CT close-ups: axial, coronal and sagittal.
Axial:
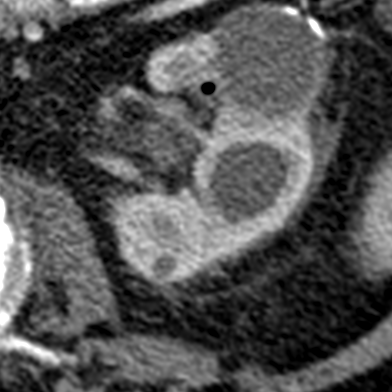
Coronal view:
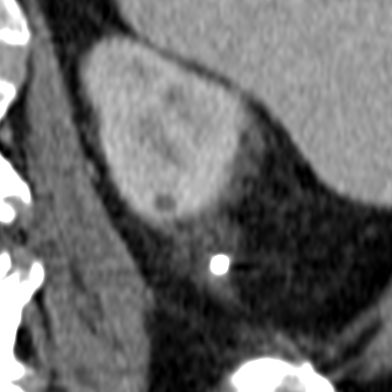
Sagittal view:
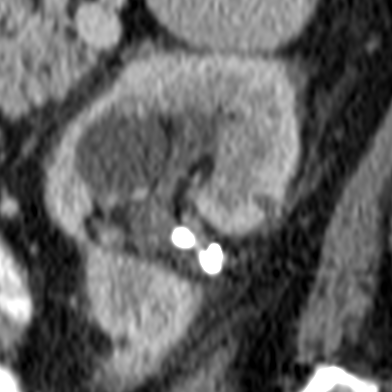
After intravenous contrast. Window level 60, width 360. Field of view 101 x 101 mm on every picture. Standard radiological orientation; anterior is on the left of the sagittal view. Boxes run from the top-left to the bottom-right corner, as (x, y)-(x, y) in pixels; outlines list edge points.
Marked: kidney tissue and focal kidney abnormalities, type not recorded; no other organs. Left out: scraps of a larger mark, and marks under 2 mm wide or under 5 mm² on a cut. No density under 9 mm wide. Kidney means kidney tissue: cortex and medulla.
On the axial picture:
Left kidney tissue: outline (201, 38) (210, 39) (210, 57) (207, 60) (207, 66) (216, 71) (217, 79) (240, 106) (249, 124) (255, 124) (265, 118) (284, 118) (310, 96) (315, 97) (314, 186) (310, 193) (310, 204) (304, 207) (304, 212) (300, 217) (295, 216) (280, 231) (275, 232) (259, 245) (248, 249) (242, 255) (225, 262) (219, 268) (207, 268) (175, 279) (172, 274) (177, 268) (176, 260) (171, 255) (162, 255) (150, 267) (154, 277) (151, 280) (144, 278) (124, 261) (123, 247) (110, 214) (107, 196) (121, 198) (124, 195) (136, 195) (139, 198) (148, 198) (151, 195) (194, 195) (200, 189) (200, 160) (210, 139) (208, 132) (213, 129) (213, 112) (210, 103) (201, 98) (199, 92) (191, 88) (182, 88) (179, 91) (158, 91) (150, 83) (150, 66) (157, 55) (171, 48) (177, 48) (188, 41) (198, 41); the slice crosses its interpolar region.
The left kidney has a lesion of 7 by 6 mm, posteromedial part, outline (161, 255) (172, 255) (177, 261) (177, 269) (169, 278) (164, 278) (158, 281) (154, 278) (153, 273) (150, 270) (150, 266). The left kidney has a lesion of 32 by 31 mm, anterior part, outline (246, 4) (278, 4) (296, 11) (314, 26) (327, 46) (324, 69) (310, 97) (285, 118) (266, 118) (253, 125) (247, 123) (240, 107) (217, 80) (216, 72) (207, 67) (207, 59) (210, 56) (211, 28) (215, 27) (228, 11); mean about 20 HU, near water density. The left kidney has a lesion of 23 by 19 mm, outline (236, 141) (245, 144) (261, 141) (276, 148) (287, 159) (287, 177) (277, 200) (250, 221) (242, 222) (239, 225) (228, 221) (210, 207) (210, 173) (213, 170) (214, 162) (221, 152); mean about 10 HU, near water density.
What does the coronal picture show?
Left kidney tissue: outline (112, 33) (139, 38) (149, 47) (181, 65) (201, 72) (230, 89) (240, 92) (237, 127) (243, 137) (243, 143) (234, 162) (233, 186) (225, 196) (221, 214) (211, 223) (204, 224) (197, 229) (174, 228) (154, 221) (118, 197) (100, 158) (92, 134) (93, 122) (78, 94) (77, 86) (77, 68) (90, 46) (97, 39).
The left kidney has a lesion of 6 by 5 mm, outline (160, 194) (167, 194) (172, 196) (176, 201) (176, 210) (171, 212) (157, 211) (154, 207) (154, 199) (157, 195).
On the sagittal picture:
Left kidney tissue: outline (156, 49) (227, 50) (263, 55) (293, 67) (301, 89) (298, 107) (298, 129) (301, 140) (298, 149) (298, 163) (284, 200) (278, 202) (269, 195) (257, 195) (254, 198) (257, 206) (260, 210) (270, 213) (270, 217) (256, 234) (246, 240) (232, 241) (219, 234) (207, 223) (195, 204) (195, 191) (204, 183) (216, 161) (217, 141) (230, 123) (227, 119) (215, 118) (207, 113) (176, 113) (169, 118) (163, 118) (145, 107) (114, 107) (107, 112) (97, 114) (85, 129) (75, 155) (75, 162) (84, 181) (96, 189) (96, 194) (92, 197) (90, 215) (82, 220) (90, 226) (92, 235) (97, 240) (113, 245) (122, 252) (135, 253) (137, 261) (141, 264) (153, 264) (174, 275) (184, 277) (190, 287) (200, 288) (211, 295) (211, 302) (190, 338) (167, 358) (144, 384) (132, 391) (113, 391) (117, 387) (116, 383) (86, 383) (86, 376) (106, 352) (88, 315) (87, 299) (80, 280) (80, 255) (63, 234) (52, 203) (40, 185) (38, 159) (55, 138) (54, 133) (64, 129) (104, 90) (118, 68) (140, 55) (149, 54).
26 by 22 mm lesion of the left kidney, anterior part, outline (113, 107) (147, 107) (160, 115) (159, 122) (167, 163) (131, 194) (106, 194) (99, 189) (89, 187) (83, 181) (75, 164) (77, 147) (86, 126) (96, 114) (106, 112). Lesion of the left kidney, at (91, 380)-(121, 391); only its edge is cut here. 7 by 5 mm lesion of the left kidney, posterior interpolar region, outline (257, 194) (268, 194) (273, 196) (278, 202) (277, 208) (272, 212) (262, 212) (260, 211) (255, 205) (253, 197).
Axial (148, 253)-(179, 283), coronal (152, 192)-(178, 214) and sagittal (251, 192)-(280, 214) show the same lesion: left kidney, posteromedial interpolar region, 7 x 7 x 5 mm (transverse x AP x craniocaudal).